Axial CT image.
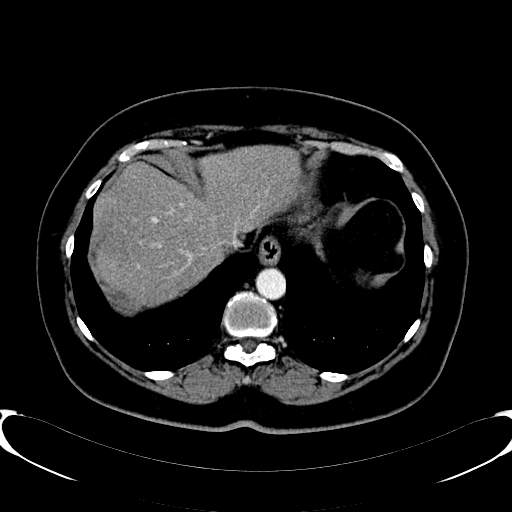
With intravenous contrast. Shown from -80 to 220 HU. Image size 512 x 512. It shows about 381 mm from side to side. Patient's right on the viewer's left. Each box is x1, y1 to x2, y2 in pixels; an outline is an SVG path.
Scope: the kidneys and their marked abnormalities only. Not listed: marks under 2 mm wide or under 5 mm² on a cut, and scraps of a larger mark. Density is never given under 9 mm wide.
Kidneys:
No kidney is on this slice, which lies about 5 cm above the level of the kidneys.